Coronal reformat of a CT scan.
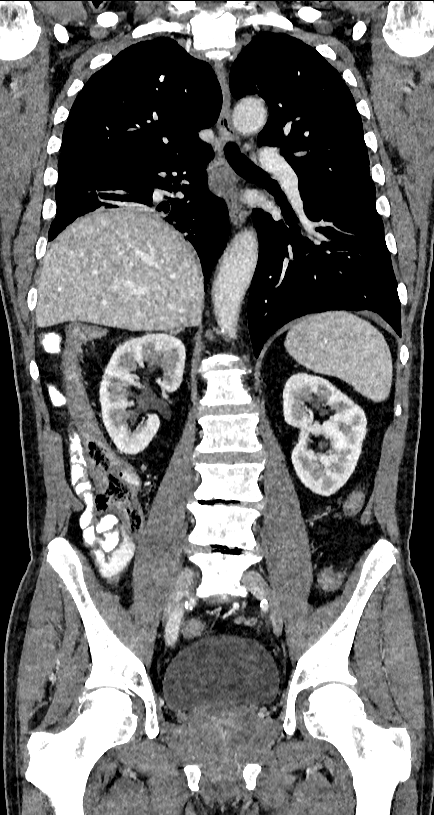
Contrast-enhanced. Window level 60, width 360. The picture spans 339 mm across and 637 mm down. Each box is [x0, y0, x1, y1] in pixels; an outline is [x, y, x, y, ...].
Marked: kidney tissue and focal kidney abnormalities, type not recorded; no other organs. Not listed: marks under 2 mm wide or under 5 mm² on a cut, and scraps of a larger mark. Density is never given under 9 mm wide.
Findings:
Right kidney [97, 332, 188, 457]. Left kidney [281, 371, 369, 498].
No focal abnormality is marked in either kidney on this image.